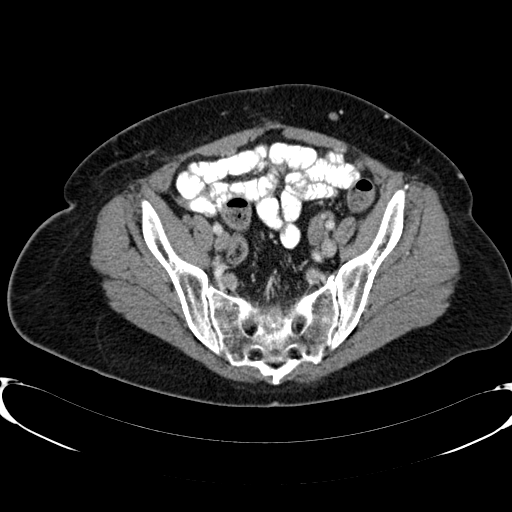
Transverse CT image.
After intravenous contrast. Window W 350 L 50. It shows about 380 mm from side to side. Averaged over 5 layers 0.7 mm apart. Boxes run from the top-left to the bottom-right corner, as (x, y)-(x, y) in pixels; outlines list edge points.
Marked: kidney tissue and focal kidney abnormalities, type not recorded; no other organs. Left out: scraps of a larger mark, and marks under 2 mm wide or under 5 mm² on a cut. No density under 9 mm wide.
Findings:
The slice lies below the level of the kidneys, by about 10 cm; no kidney tissue is cut.